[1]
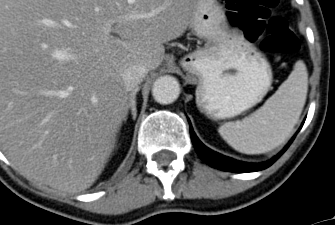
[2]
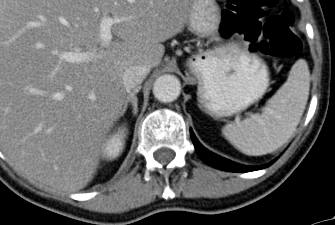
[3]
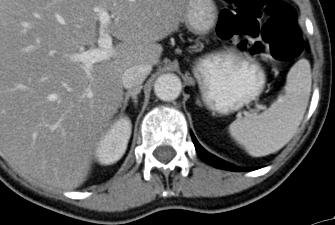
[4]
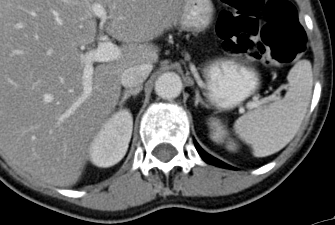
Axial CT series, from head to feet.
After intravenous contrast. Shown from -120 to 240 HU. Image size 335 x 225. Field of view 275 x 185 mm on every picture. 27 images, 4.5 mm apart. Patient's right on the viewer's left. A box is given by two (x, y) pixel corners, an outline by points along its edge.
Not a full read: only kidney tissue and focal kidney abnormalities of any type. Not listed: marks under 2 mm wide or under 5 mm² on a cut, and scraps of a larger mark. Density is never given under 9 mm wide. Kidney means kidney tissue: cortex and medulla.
Right kidney: first seen on image 2. The left kidney comes into view on image 4. Images 1 to 4: no abnormality recorded.
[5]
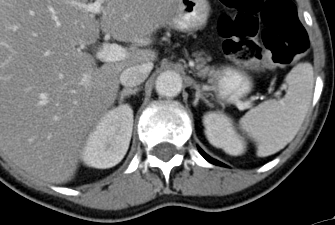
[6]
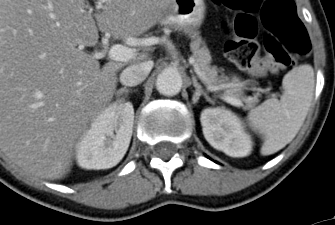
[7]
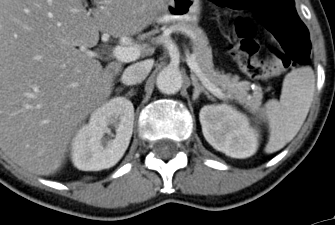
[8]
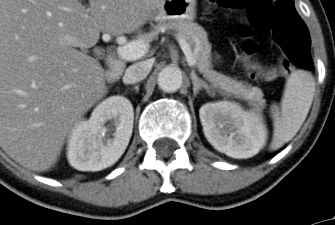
On image 7, right kidney (70, 95)-(136, 173) and left kidney (198, 103)-(261, 160). No abnormality is marked on images 5 to 8.
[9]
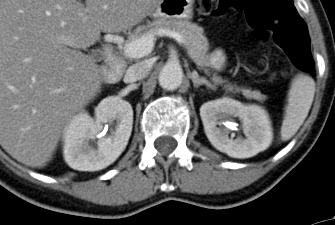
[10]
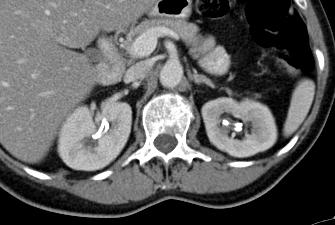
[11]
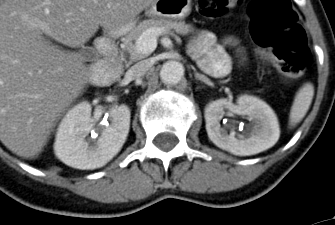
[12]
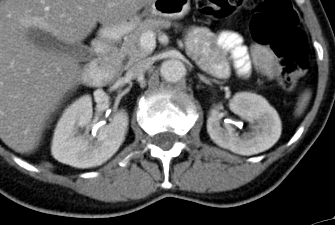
Image 9: right kidney (61, 95)-(135, 173) and left kidney (198, 95)-(275, 161). Images 9 to 12: no abnormality recorded.
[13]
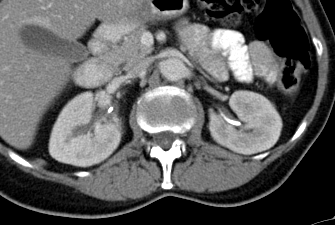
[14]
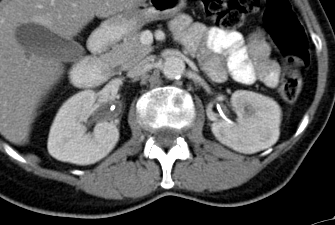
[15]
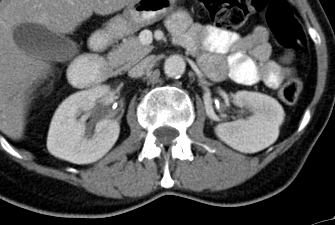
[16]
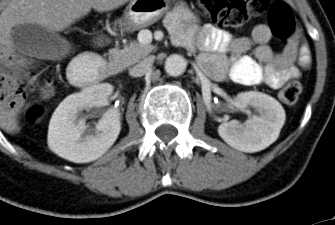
On image 13, right kidney (47, 90)-(123, 169) and left kidney (207, 88)-(284, 157). No abnormality is marked on images 13 to 16.
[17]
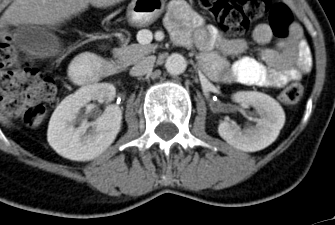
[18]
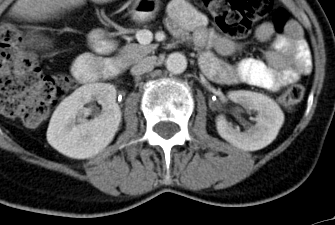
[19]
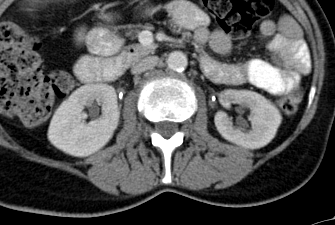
Image 19: right kidney (46, 82)-(121, 159) and left kidney (213, 88)-(284, 152). Images 17 to 19: no abnormality recorded.
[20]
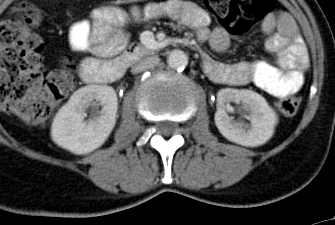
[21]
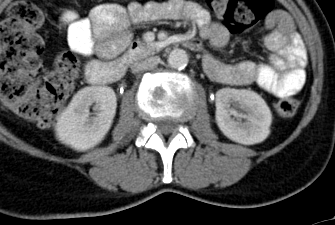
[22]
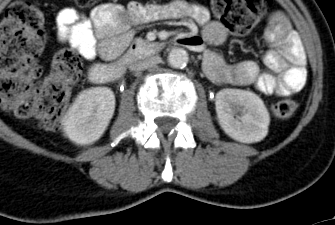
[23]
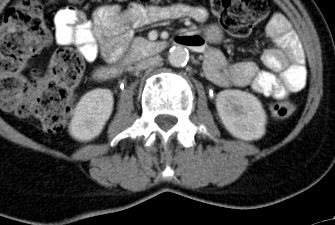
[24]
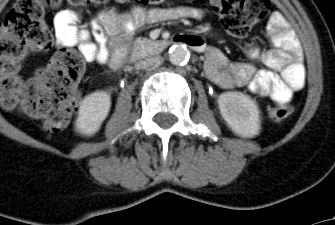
On image 21, right kidney (55, 82)-(118, 152) and left kidney (213, 86)-(275, 147). Images 20 to 24: no abnormality recorded.
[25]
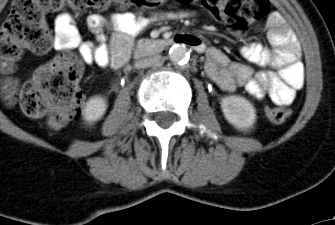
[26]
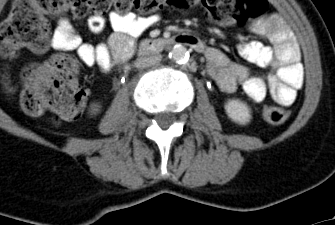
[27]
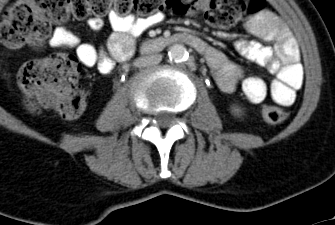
Image 25: right kidney (81, 93)-(108, 128) and left kidney (219, 93)-(258, 134). Images 25 to 27: no abnormality recorded. Right kidney: last seen on image 25. The left kidney ends on image 26.
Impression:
Right kidney: about 11.5 cm long, about 190 mL of kidney tissue, no marked abnormalities.
The left kidney measures about 11 cm from pole to pole (tissue volume about 150 mL), with no marked abnormalities.